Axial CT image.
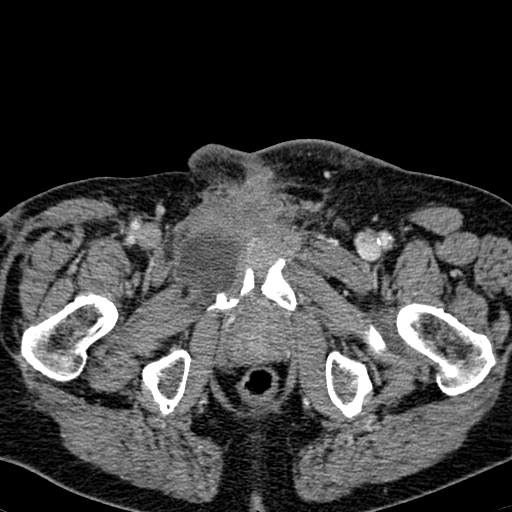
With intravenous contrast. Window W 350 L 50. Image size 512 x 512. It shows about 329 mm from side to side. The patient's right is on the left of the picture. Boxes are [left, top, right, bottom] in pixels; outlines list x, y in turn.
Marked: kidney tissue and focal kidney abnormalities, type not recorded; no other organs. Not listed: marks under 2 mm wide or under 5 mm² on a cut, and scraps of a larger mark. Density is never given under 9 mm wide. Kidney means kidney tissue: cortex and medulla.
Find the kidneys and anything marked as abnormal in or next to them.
The slice lies below the level of the kidneys, by roughly 18 cm; no kidney tissue is cut.